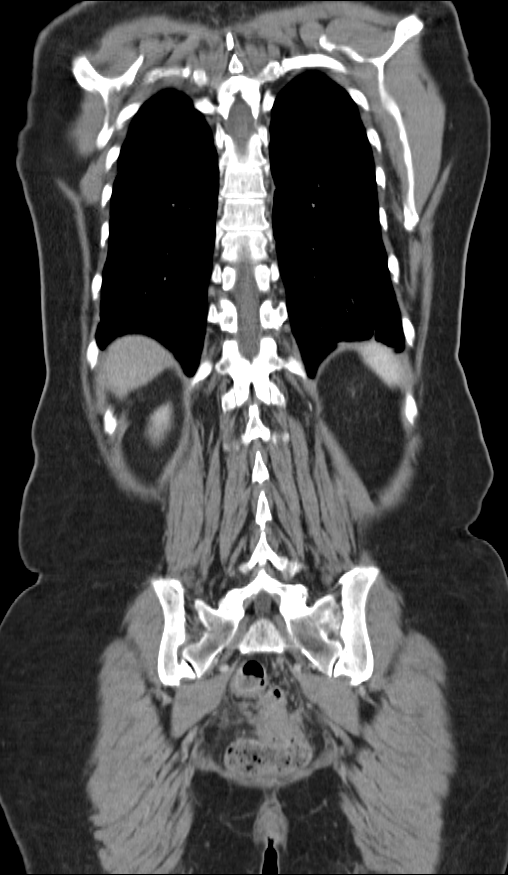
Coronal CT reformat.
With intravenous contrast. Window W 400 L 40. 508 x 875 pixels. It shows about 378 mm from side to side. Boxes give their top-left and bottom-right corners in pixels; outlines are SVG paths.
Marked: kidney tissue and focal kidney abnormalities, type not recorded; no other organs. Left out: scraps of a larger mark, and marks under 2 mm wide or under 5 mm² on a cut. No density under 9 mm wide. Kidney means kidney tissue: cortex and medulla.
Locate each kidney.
Right kidney x1=149 y1=404 x2=173 y2=444. No left kidney on this image.
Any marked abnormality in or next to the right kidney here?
No. The right kidney shows no marked focal lesion here.
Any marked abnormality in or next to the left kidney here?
No.